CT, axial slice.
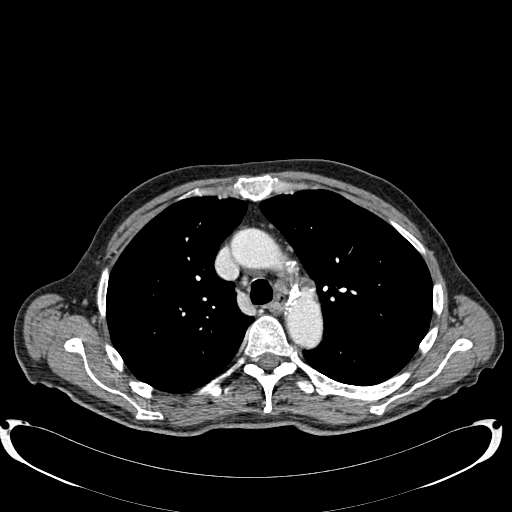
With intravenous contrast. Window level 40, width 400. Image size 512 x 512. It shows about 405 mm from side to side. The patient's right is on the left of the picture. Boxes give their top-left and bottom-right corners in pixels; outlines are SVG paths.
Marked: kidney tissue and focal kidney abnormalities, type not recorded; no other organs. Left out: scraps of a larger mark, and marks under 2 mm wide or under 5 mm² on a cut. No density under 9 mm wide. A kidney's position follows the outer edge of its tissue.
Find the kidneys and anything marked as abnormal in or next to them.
No kidney is on this slice, which lies about 21 cm above the level of the kidney.